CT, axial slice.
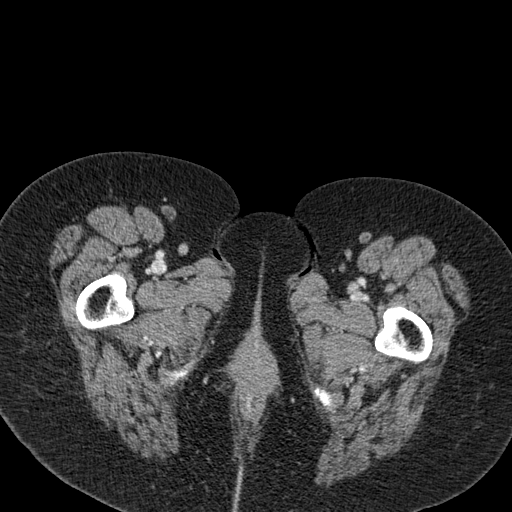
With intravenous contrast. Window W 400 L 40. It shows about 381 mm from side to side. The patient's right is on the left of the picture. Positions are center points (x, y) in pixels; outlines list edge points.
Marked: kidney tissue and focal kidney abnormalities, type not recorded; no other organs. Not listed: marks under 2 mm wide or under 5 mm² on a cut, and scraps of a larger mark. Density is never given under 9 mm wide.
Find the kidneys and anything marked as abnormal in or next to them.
No kidney is on this slice, which lies roughly 21 cm below the level of the kidneys.